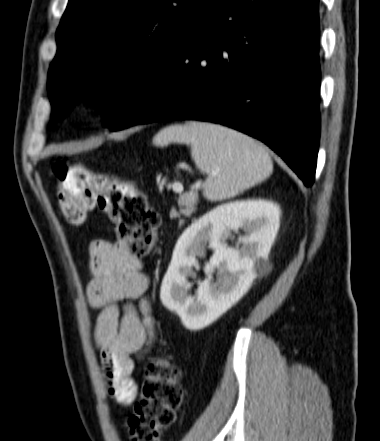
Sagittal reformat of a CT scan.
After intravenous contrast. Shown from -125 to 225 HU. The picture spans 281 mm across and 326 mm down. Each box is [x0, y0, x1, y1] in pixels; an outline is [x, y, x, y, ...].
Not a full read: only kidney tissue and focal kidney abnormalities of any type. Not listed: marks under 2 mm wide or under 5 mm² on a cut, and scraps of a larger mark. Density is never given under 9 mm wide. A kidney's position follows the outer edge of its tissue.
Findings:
Left kidney tissue: outline [238, 201, 267, 201, 272, 203, 280, 211, 281, 216, 278, 235, 272, 245, 269, 256, 267, 258, 260, 257, 255, 260, 253, 270, 257, 278, 250, 286, 248, 292, 235, 305, 211, 325, 200, 331, 190, 331, 185, 328, 176, 314, 172, 313, 167, 309, 162, 304, 161, 301, 161, 284, 172, 259, 173, 251, 176, 246, 177, 240, 181, 234, 195, 220, 201, 216, 217, 207].
[{"finding": "focal lesion", "kidney": "left", "site": "posterior mid portion", "size": "16 x 14 mm", "density": "mean about 20 HU, darker than the nearby kidney tissue (about 130 HU)", "location": "[252, 256, 272, 279]"}]